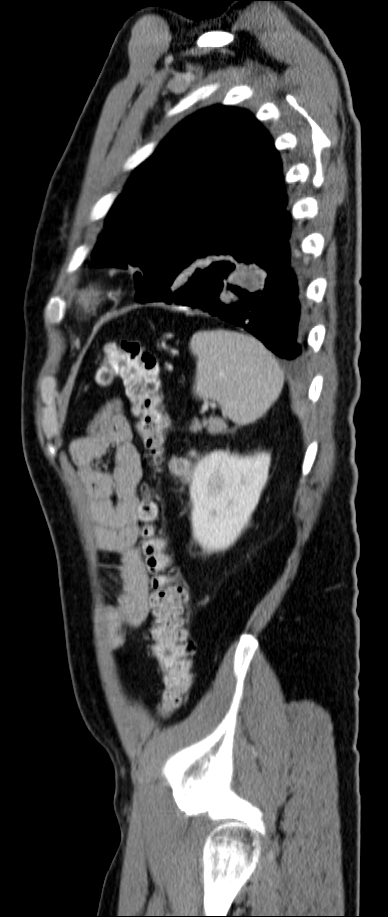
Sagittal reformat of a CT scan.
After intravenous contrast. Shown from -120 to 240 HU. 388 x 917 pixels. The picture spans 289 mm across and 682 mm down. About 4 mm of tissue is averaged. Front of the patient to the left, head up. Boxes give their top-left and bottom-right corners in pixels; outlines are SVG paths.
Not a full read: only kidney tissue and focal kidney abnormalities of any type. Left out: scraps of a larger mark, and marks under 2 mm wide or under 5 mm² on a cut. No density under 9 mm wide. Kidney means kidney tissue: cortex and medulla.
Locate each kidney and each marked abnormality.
Left kidney tissue: outline M217 451L241 456H249L265 453L268 456L270 467L269 477L253 514L238 538L228 549L220 552H211L201 546L196 540L193 532L190 482L193 472L196 468L208 466L198 465L199 461L204 459L209 454Z.
Focal abnormality of the left kidney, anterior part, 31 by 15 mm, outline M172 457H179L180 458L184 457L187 459H190L197 466H209L205 468L195 467L192 469L191 475L180 477L170 472L168 468L167 462Z; mean about 90 HU, hypodense to the adjacent parenchyma (160 HU).